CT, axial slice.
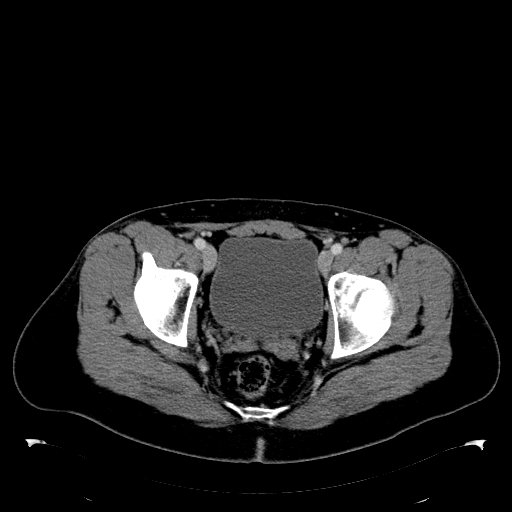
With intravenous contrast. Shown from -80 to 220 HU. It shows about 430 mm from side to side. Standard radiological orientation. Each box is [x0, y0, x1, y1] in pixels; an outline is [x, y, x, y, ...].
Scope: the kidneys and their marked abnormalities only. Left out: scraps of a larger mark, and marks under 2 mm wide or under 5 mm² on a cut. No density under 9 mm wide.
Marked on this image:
No kidney is on this slice, which lies roughly 18 cm below the level of the kidneys.